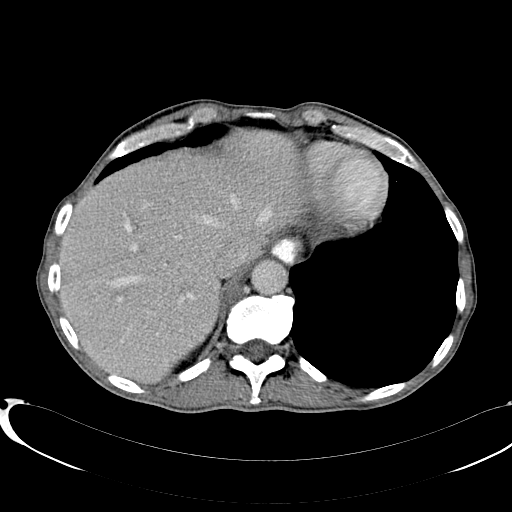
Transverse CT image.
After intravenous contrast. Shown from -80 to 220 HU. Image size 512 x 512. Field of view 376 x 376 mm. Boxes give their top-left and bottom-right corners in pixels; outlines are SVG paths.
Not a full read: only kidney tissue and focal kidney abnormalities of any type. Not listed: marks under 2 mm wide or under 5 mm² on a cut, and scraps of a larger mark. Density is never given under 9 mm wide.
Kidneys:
This slice is less than 3 cm above the level of the kidneys and shows no kidney.